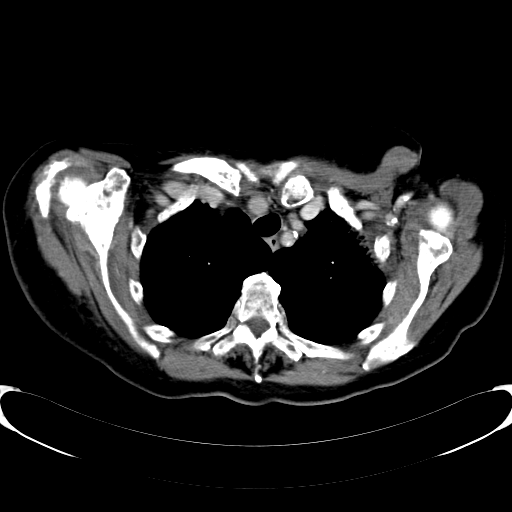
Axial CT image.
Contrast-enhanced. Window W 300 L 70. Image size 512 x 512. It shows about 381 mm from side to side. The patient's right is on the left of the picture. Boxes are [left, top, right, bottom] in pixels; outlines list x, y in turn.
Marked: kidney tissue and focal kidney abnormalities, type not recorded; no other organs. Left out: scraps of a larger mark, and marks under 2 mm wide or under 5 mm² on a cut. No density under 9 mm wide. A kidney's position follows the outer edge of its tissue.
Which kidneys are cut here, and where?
This slice is about 17 cm above the level of the kidneys and shows no kidney.
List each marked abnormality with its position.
None.